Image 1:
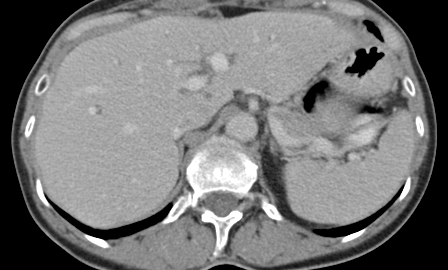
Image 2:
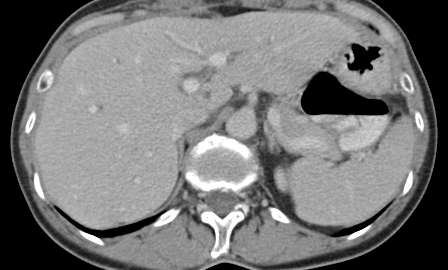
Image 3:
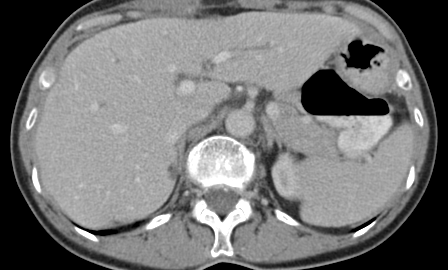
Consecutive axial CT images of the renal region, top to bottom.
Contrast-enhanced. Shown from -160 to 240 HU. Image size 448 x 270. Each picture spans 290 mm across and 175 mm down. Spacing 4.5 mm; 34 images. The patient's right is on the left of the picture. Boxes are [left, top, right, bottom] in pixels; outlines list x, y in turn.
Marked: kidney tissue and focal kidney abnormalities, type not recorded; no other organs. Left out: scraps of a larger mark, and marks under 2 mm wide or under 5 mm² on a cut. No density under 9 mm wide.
The left kidney comes into view on image 2. Image 3: left kidney [270, 154, 300, 198]. No focal lesion is marked on images 1 to 3.
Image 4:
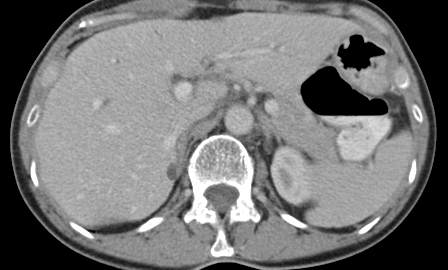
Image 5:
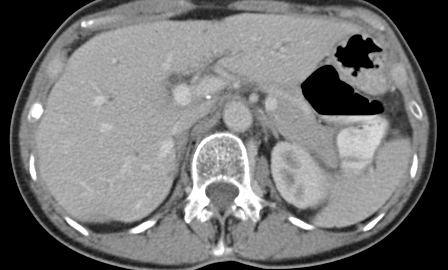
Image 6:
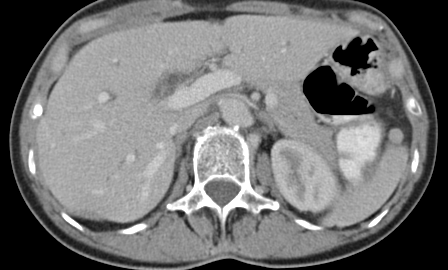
Image 6: left kidney [269, 137, 338, 214]. Images 4 to 6: no focal lesion recorded.
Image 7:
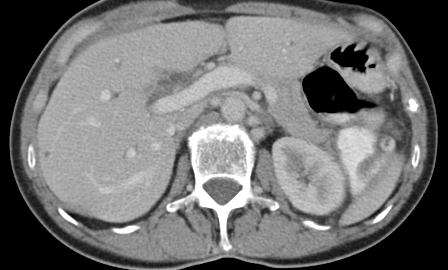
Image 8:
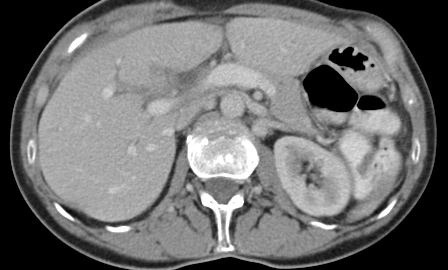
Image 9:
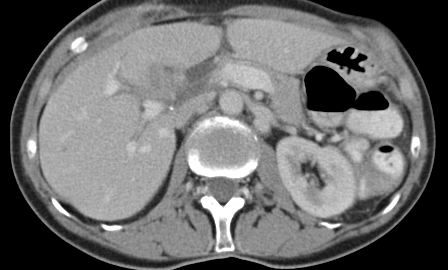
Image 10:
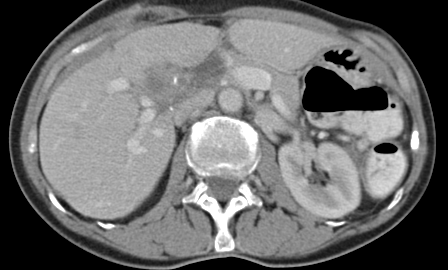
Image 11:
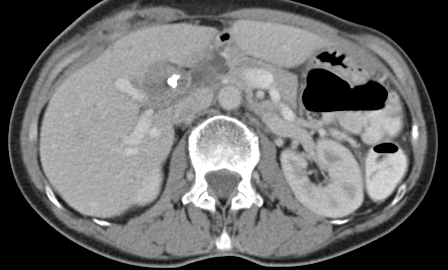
The right kidney comes into view on image 11. On image 10, left kidney [277, 141, 362, 220]. No focal lesion is marked on images 7 to 11.
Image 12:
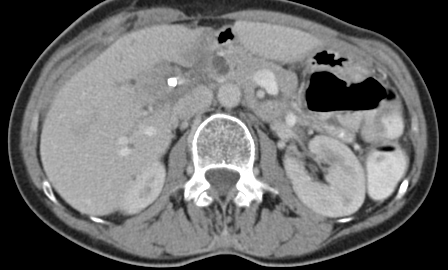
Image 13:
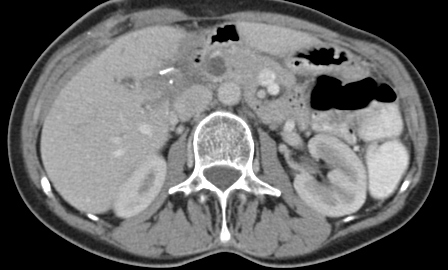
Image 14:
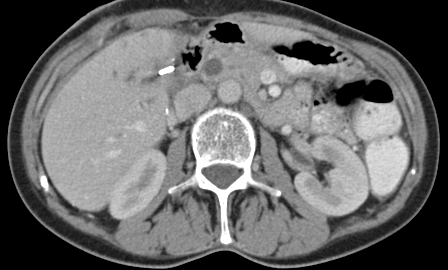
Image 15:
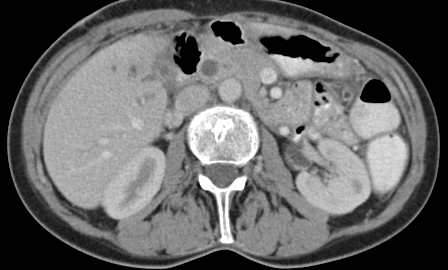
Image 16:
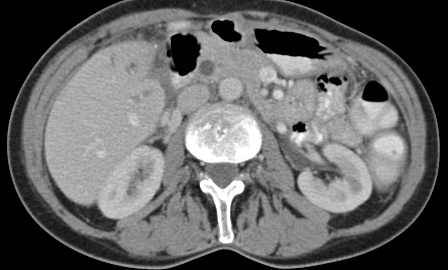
On image 12, right kidney [119, 159, 167, 216] and left kidney [281, 134, 367, 219]. Images 12 to 16: no focal lesion recorded.
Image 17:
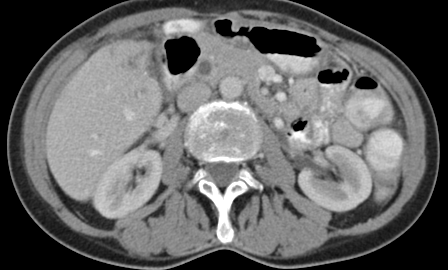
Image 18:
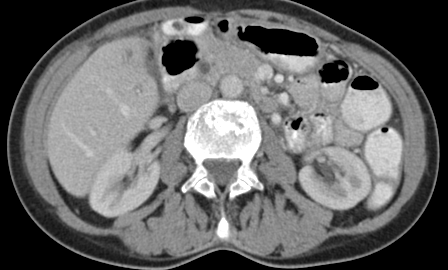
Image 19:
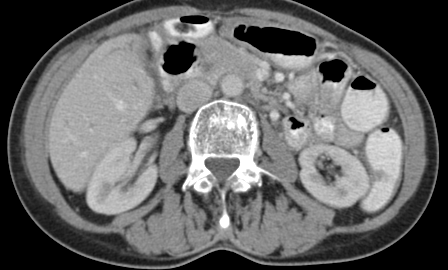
Image 19: right kidney [85, 136, 160, 216] and left kidney [297, 142, 371, 211].
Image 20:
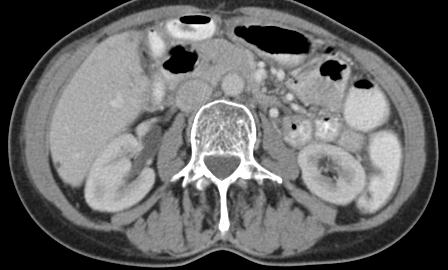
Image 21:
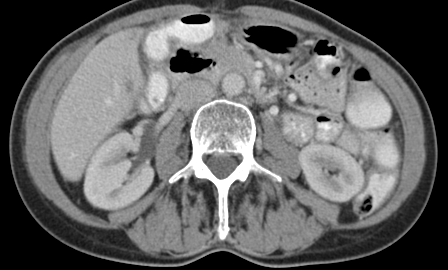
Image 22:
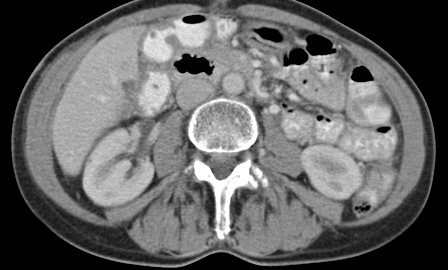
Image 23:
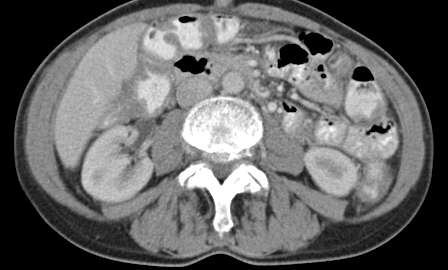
On image 20, right kidney [82, 131, 157, 214] and left kidney [297, 140, 368, 208].
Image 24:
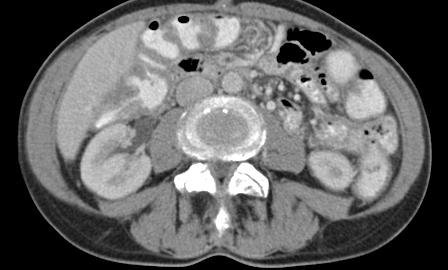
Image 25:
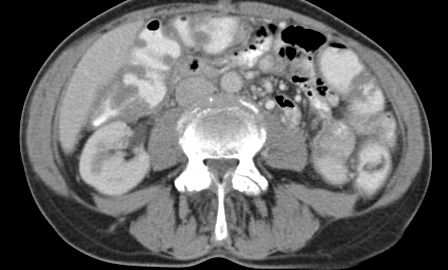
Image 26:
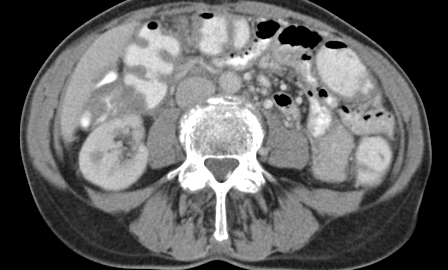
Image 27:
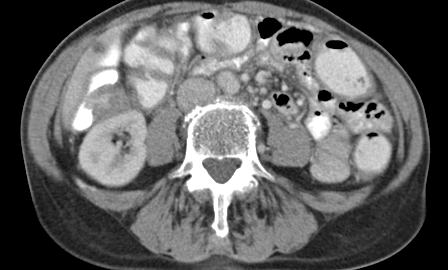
Image 25: right kidney [77, 120, 151, 197] and left kidney [309, 153, 349, 188]. Left kidney: last seen on image 25.
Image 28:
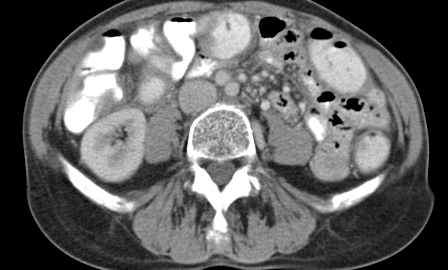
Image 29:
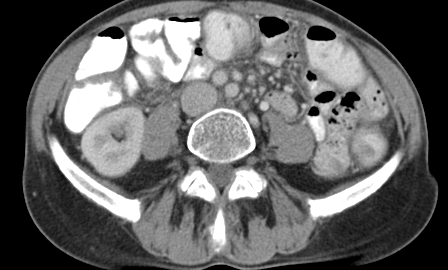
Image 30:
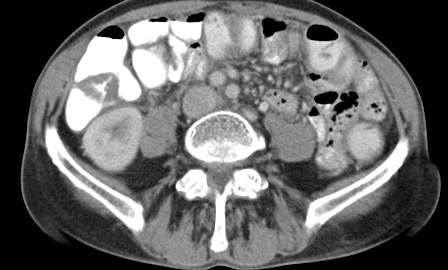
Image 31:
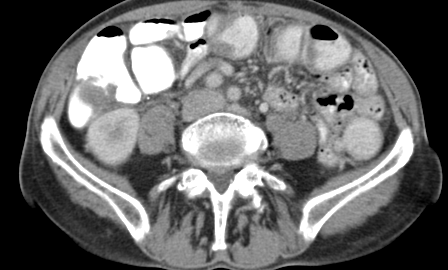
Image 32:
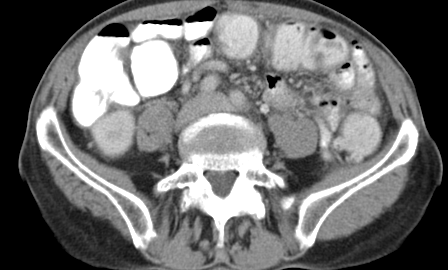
On image 31, right kidney [84, 106, 142, 166]. No focal lesion is marked on images 28 to 32.
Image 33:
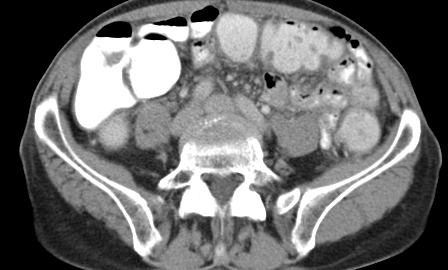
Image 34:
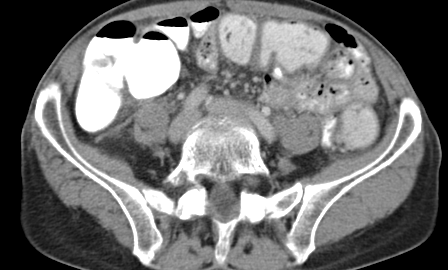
Image 33: right kidney [98, 113, 133, 152]. No focal lesion is marked on images 33 to 34. Right kidney: last seen on image 33.
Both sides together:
Right kidney: about 12 cm long, about 120 mL of kidney tissue.
The left kidney measures about 11.5 cm from pole to pole (tissue volume about 130 mL), with no marked focal lesions.